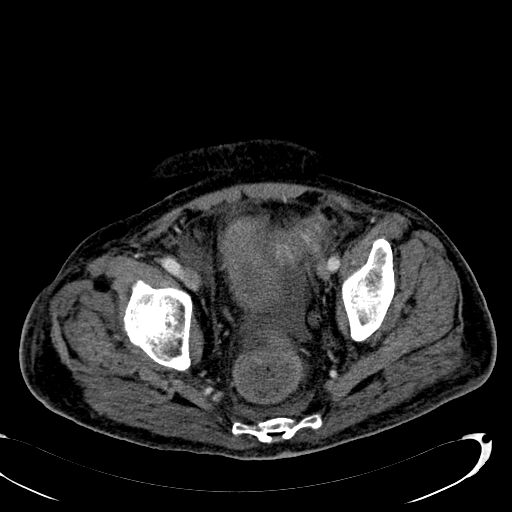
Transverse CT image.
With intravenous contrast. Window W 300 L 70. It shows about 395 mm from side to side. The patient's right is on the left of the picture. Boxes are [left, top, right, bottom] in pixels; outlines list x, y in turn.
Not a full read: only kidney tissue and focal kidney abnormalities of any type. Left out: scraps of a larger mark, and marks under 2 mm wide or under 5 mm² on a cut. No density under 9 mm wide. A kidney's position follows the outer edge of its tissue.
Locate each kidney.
No kidney is on this slice, which lies roughly 9 cm below the level of the kidneys.
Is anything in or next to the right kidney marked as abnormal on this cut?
No.
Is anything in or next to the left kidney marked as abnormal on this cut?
No.